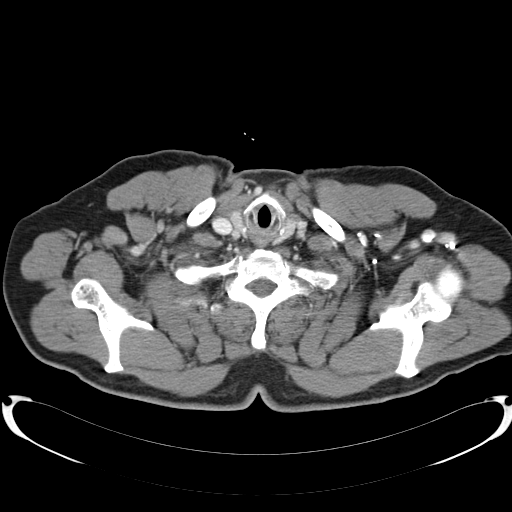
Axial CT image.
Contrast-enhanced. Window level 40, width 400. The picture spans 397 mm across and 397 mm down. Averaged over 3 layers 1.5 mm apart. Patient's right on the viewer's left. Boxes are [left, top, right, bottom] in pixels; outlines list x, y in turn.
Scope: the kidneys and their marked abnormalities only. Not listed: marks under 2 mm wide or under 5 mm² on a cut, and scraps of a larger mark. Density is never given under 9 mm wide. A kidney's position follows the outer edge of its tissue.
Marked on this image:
No kidney is on this slice, which lies about 28 cm above the level of the kidneys.